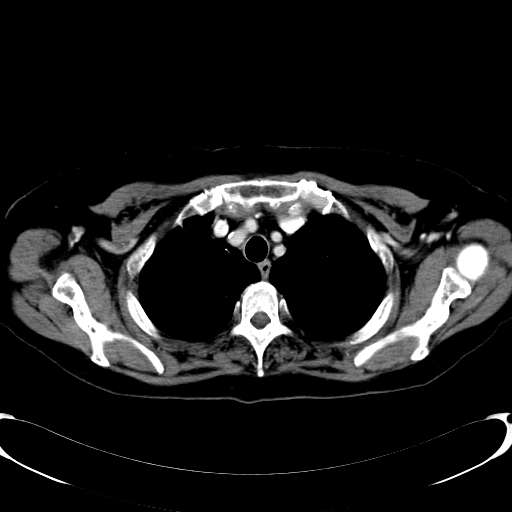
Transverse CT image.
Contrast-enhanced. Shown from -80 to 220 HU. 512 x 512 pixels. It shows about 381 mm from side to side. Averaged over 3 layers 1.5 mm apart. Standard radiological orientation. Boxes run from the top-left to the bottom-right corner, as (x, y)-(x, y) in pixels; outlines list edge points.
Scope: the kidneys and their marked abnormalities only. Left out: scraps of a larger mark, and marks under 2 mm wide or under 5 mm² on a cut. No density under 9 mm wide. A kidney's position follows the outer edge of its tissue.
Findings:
This slice is roughly 23 cm above the level of the kidney and shows no kidney.